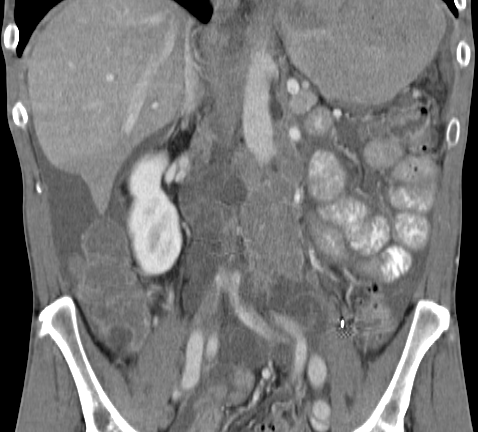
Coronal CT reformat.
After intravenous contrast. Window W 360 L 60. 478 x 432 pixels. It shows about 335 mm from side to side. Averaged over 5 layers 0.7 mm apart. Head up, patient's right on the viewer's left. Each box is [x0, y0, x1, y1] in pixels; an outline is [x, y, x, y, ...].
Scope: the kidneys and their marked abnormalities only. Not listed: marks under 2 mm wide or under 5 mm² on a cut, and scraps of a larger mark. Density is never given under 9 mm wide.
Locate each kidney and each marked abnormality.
The right renal parenchyma is at [127, 153, 183, 278]. The left kidney is not seen on this cut.
The right kidney shows no marked focal abnormality here.